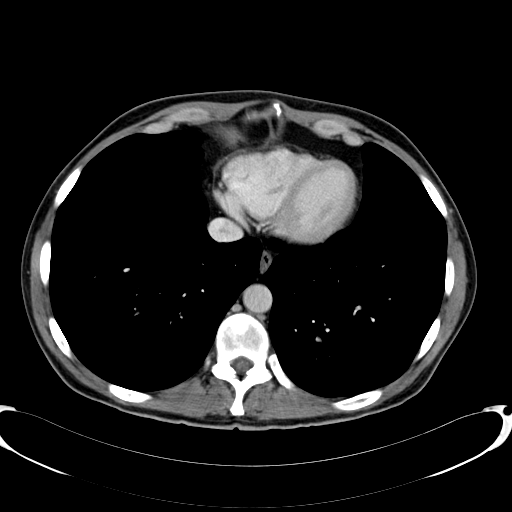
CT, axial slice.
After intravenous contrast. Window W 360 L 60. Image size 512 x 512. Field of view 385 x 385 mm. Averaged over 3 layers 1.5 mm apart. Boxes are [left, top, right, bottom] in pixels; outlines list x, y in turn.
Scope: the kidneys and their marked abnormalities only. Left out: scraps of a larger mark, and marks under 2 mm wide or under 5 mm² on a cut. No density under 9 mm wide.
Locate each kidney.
The slice lies above the level of the kidneys, by about 7 cm; no kidney tissue is cut.
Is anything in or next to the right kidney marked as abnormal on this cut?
No.
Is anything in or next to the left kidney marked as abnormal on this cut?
No.